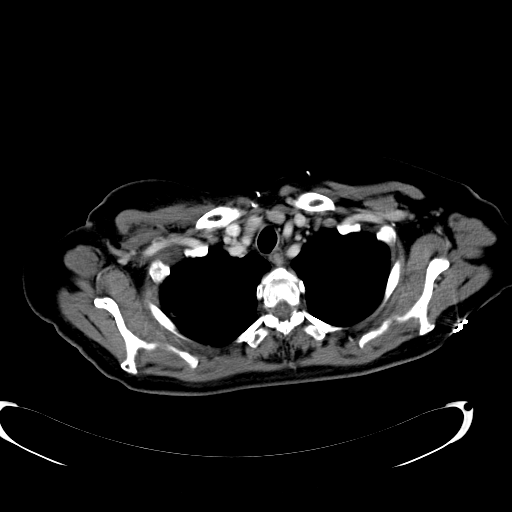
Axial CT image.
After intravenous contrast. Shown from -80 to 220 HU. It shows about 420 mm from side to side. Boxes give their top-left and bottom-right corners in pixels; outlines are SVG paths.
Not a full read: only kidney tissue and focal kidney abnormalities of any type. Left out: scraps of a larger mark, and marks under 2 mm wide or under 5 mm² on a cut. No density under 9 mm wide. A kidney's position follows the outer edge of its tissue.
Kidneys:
The slice lies above the level of the kidneys, by about 23 cm; no kidney tissue is cut.